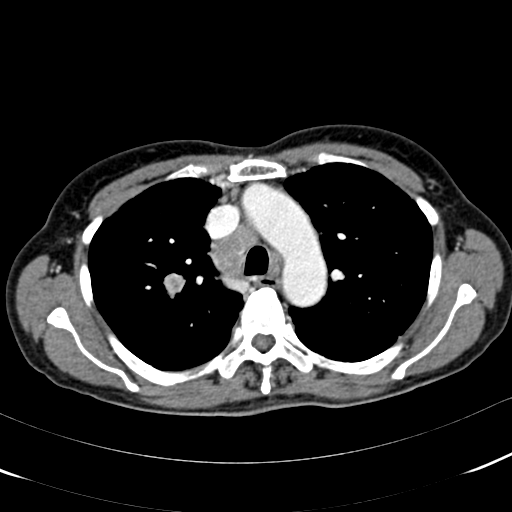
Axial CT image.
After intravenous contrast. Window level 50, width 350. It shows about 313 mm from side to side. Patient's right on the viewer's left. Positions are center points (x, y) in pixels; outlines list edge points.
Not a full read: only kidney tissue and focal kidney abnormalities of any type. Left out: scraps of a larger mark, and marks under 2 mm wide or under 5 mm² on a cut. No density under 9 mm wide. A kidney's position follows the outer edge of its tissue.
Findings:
No kidney is on this slice, which lies roughly 16 cm above the level of the kidneys.